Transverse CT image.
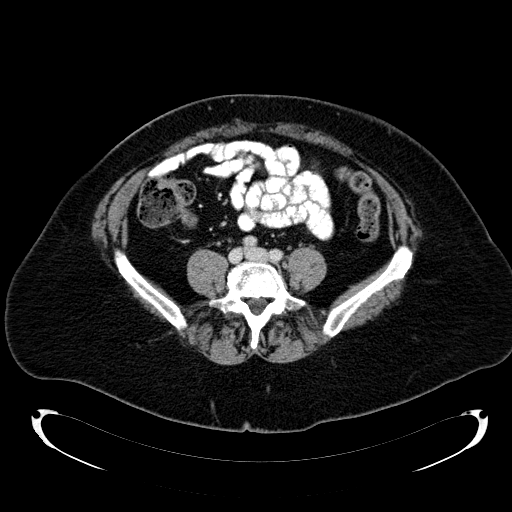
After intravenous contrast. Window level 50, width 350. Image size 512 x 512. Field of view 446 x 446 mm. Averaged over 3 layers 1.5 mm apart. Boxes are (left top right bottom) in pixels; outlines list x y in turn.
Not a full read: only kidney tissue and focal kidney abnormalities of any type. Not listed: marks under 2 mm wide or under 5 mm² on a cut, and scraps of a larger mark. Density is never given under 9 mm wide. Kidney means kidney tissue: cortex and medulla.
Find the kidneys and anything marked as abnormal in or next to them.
The slice lies below the level of the kidneys, by about 3 cm; no kidney tissue is cut.